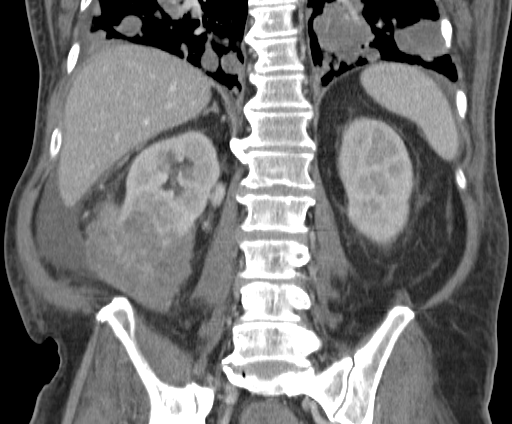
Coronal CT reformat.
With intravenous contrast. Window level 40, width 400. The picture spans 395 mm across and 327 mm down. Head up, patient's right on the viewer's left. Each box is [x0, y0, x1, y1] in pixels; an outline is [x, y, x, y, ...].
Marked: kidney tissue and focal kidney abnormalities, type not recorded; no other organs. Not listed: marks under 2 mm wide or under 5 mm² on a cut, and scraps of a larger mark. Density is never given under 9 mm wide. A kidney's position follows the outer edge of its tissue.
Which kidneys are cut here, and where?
Right kidney tissue: outline [193, 129, 202, 131, 213, 144, 219, 162, 219, 176, 216, 183, 210, 191, 206, 201, 206, 206, 201, 216, 193, 227, 187, 229, 187, 233, 179, 234, 175, 233, 174, 228, 167, 227, 172, 222, 171, 222, 150, 222, 148, 221, 148, 218, 146, 216, 132, 214, 133, 212, 129, 210, 125, 205, 127, 193, 127, 177, 132, 163, 145, 148, 150, 146, 154, 142, 158, 142, 164, 138, 176, 136]. The left renal parenchyma is at [336, 116, 416, 247].
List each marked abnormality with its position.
- Abnormality of the right kidney, 98 by 85 mm, outline [100, 205, 126, 205, 130, 210, 134, 211, 132, 213, 133, 214, 147, 216, 148, 220, 151, 222, 172, 222, 168, 225, 163, 225, 161, 226, 173, 227, 175, 228, 175, 232, 180, 234, 186, 233, 187, 228, 198, 228, 196, 233, 196, 238, 194, 240, 195, 242, 192, 245, 193, 254, 188, 279, 184, 280, 180, 284, 182, 290, 171, 303, 173, 307, 170, 311, 151, 311, 141, 302, 129, 297, 124, 290, 110, 286, 104, 280, 97, 277, 86, 261, 90, 258, 86, 256, 91, 252, 88, 250, 89, 246, 85, 244, 85, 240, 88, 238, 85, 226, 90, 220, 95, 218, 94, 216, 96, 214, 100, 212, 94, 210, 95, 207]; average density 50 HU, lower than the kidney tissue beside it (about 85 HU).
No abnormality is recorded in the left kidney on this cut.